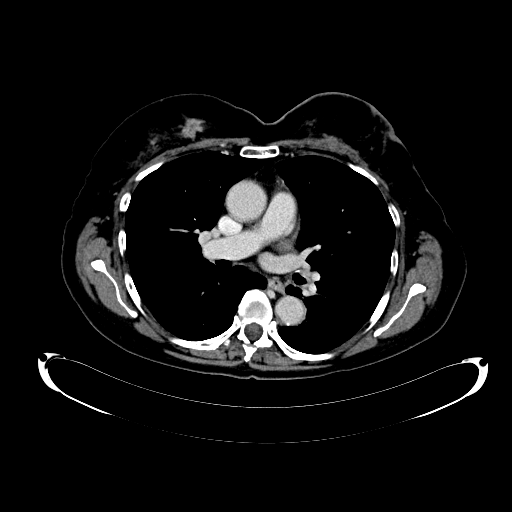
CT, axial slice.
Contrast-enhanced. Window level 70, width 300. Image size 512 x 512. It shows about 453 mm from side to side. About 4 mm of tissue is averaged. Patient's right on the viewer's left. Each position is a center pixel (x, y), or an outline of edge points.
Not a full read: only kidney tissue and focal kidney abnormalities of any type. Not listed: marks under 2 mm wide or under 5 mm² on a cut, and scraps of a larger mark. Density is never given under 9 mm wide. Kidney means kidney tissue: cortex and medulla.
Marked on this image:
The slice lies above the level of the kidneys, by about 15 cm; no kidney tissue is cut.